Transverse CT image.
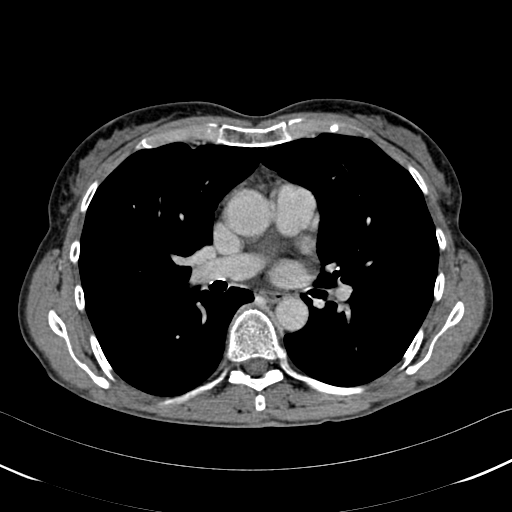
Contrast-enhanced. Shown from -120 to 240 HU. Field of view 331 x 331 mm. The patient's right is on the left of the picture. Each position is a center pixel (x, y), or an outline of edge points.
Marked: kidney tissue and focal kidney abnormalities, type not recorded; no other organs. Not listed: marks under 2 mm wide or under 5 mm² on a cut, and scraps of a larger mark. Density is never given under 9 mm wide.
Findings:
No kidney is on this slice, which lies roughly 13 cm above the level of the kidneys.